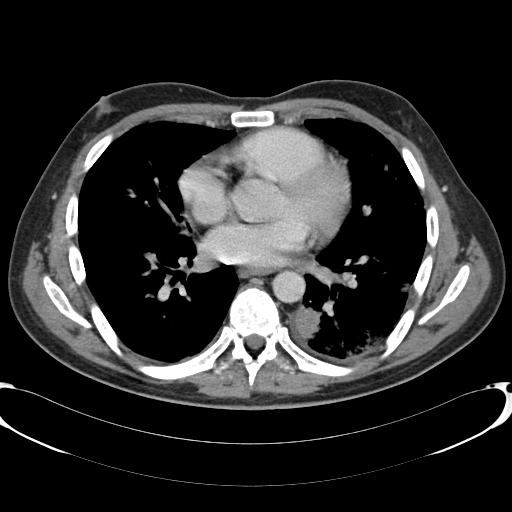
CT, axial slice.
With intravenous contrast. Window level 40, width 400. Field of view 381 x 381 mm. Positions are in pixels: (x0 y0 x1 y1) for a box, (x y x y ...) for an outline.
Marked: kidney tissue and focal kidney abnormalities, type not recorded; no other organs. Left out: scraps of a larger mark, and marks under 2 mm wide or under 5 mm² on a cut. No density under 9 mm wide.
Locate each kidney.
The slice lies above the level of the kidneys, by roughly 10 cm; no kidney tissue is cut.
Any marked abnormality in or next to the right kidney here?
No.
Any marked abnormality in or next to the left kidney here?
No.